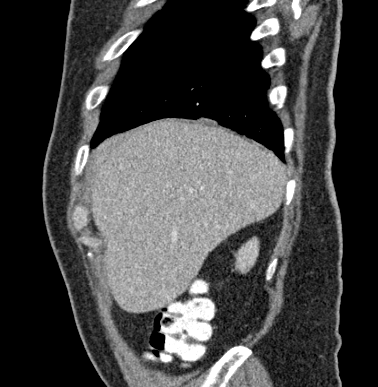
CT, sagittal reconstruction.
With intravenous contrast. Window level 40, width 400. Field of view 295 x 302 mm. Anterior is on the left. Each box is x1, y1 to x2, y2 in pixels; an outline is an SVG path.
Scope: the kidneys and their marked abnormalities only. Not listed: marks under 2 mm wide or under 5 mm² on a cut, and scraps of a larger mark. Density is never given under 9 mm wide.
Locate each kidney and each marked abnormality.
Right kidney tissue: outline M249 240H257L260 243L256 257V263L250 271H237L236 270V261L235 260L236 254L240 248L241 243Z.
The right kidney shows no marked abnormality here.